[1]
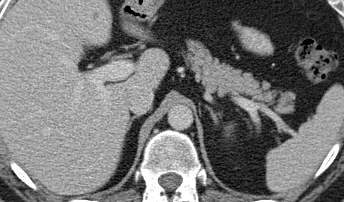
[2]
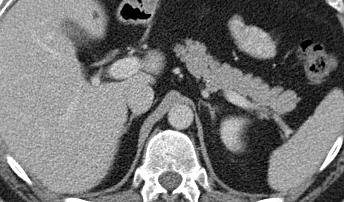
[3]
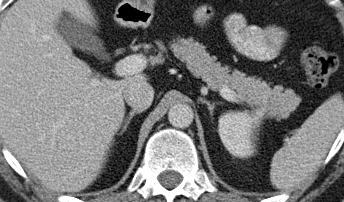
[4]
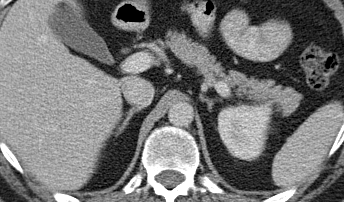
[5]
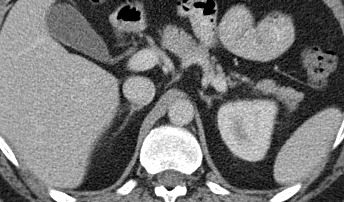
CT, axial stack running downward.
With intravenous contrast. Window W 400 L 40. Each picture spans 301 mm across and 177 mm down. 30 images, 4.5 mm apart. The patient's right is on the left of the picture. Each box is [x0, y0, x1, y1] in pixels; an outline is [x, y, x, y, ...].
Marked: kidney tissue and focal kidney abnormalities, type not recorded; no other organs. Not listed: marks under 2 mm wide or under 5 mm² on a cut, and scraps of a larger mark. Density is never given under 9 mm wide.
Left kidney: first seen on image 2. Image 5: left kidney [215, 99, 277, 163]. Images 1 to 5: no abnormality recorded.
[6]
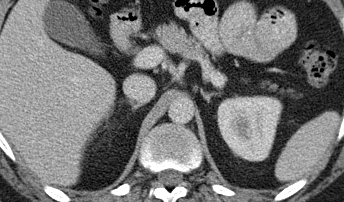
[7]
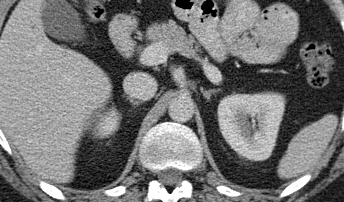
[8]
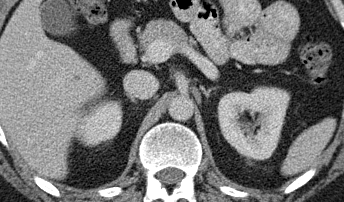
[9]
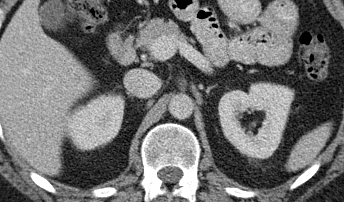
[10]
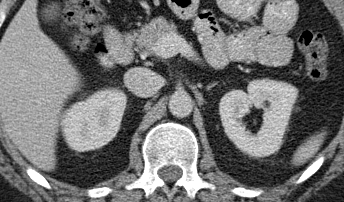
Right kidney: first seen on image 7. Image 9: right kidney [67, 93, 126, 151] and left kidney [217, 80, 296, 160]. No abnormality is marked on images 6 to 10.
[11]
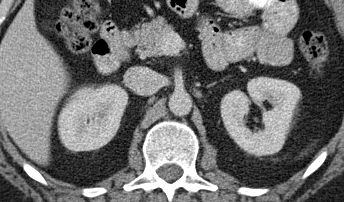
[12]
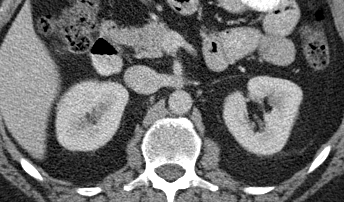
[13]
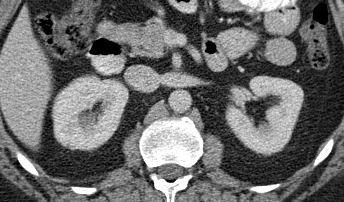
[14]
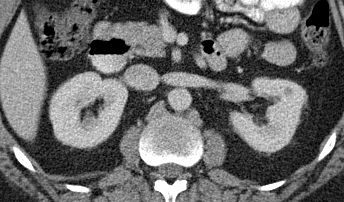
On image 12, right kidney [55, 79, 130, 152] and left kidney [222, 74, 303, 157]. The left kidney shows an abnormality that goes on past image 14.
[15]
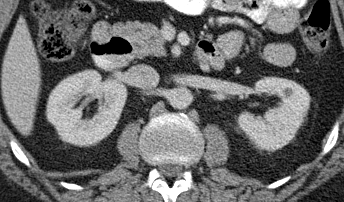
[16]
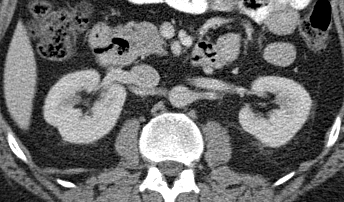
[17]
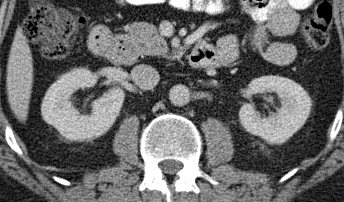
On image 15, right kidney [45, 68, 129, 147] and left kidney [235, 75, 311, 151]. The left kidney has an abnormality of 8 x 8 mm, anterolateral part, at the junction of the lower third and middle third, on images 14 to 15, widest on image 15 at [282, 86, 293, 98].
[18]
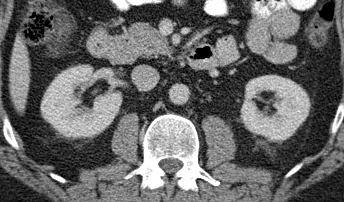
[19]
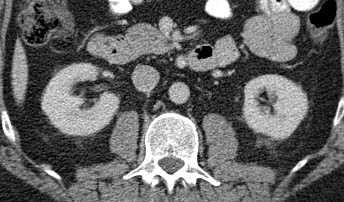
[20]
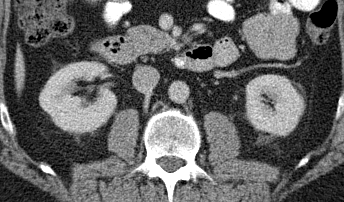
Image 18: right kidney [39, 63, 124, 140] and left kidney [240, 73, 312, 142]. Images 18 to 20: no abnormality recorded.
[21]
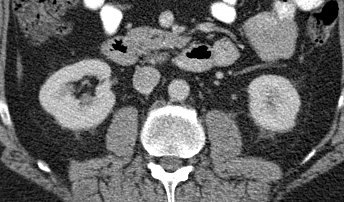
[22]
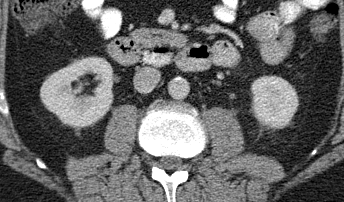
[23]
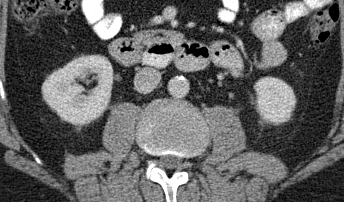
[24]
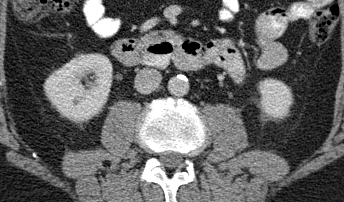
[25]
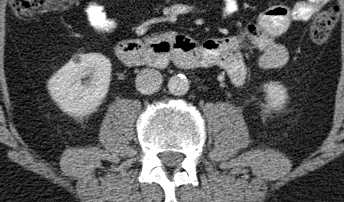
Image 21: right kidney [37, 58, 117, 131] and left kidney [247, 73, 303, 133]. Abnormality of the right kidney, posterior part, at the junction of the lower third and middle third, 7 x 6 mm, seen on image 24, [70, 97, 80, 106]. 11 x 10 mm abnormality of the right kidney, anterior lower third, on images 24 to 25, widest on image 25 at [70, 52, 84, 65]; attenuation near 20 HU, darker than the nearby kidney tissue (about 135 HU). The left kidney ends on image 25.
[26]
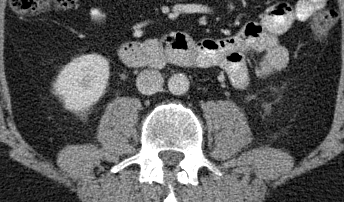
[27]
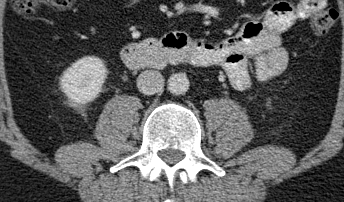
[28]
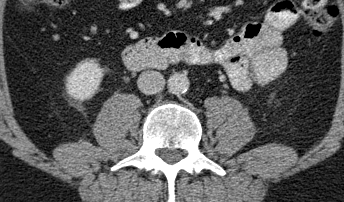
Image 26: right kidney [52, 52, 112, 113].
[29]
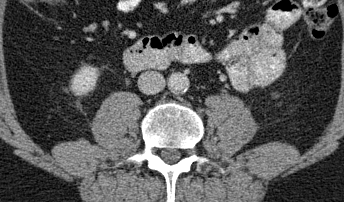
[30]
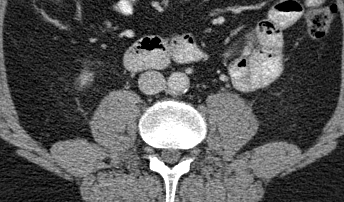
On image 30, right kidney [77, 69, 95, 88]. The right kidney ends on image 30.
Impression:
The right kidney measures about 12 cm from pole to pole (tissue volume about 210 mL), with two marked abnormalities seen on these images.
Left kidney: about 12.5 cm long, about 210 mL of kidney tissue, one marked abnormality seen on these images.